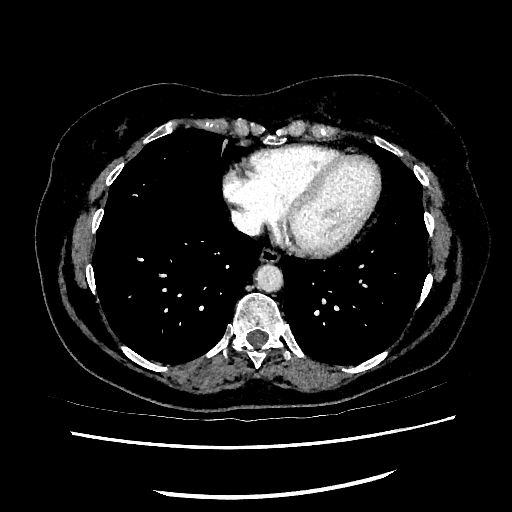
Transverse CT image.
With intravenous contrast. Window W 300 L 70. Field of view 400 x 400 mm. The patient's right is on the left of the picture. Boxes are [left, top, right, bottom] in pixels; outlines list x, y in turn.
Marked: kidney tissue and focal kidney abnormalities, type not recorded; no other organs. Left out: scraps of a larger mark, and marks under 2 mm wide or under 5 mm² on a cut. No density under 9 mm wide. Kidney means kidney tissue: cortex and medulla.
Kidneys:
No kidney is on this slice, which lies about 6 cm above the level of the kidneys.